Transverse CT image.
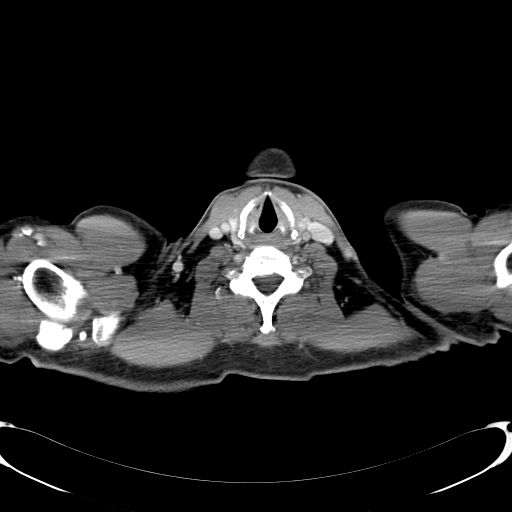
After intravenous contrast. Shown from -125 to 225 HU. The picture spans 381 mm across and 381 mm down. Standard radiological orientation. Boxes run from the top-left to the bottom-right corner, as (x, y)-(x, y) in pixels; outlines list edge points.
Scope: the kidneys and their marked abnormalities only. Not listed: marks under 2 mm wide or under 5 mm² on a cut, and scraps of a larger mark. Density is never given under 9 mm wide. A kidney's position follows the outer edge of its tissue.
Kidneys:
The slice lies above the level of the kidneys, by about 30 cm; no kidney tissue is cut.